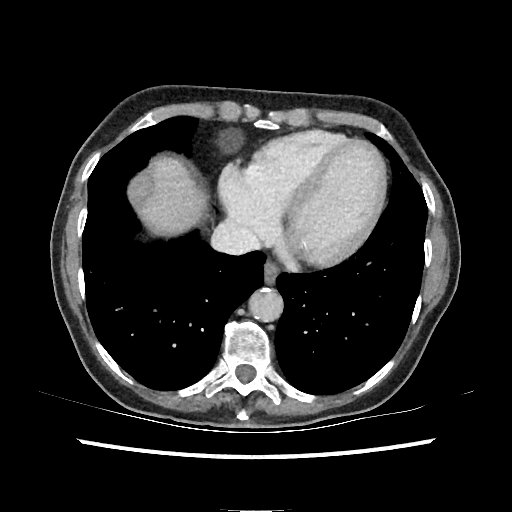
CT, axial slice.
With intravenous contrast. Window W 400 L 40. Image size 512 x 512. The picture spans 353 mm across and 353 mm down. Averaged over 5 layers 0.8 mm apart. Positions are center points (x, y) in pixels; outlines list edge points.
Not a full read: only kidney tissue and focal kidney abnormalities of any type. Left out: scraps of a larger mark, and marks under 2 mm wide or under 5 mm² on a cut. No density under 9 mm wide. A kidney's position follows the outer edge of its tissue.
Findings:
No kidney is on this slice, which lies roughly 6 cm above the level of the kidneys.